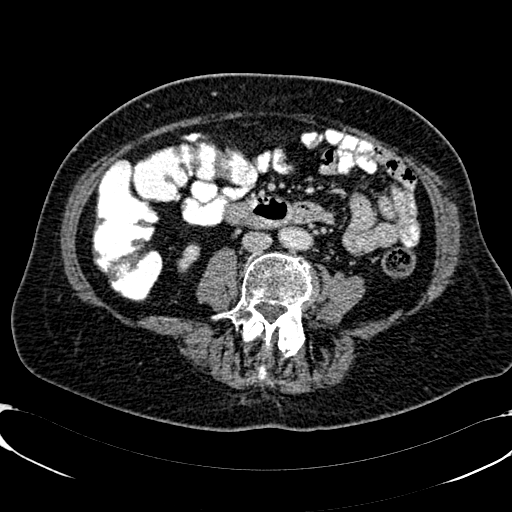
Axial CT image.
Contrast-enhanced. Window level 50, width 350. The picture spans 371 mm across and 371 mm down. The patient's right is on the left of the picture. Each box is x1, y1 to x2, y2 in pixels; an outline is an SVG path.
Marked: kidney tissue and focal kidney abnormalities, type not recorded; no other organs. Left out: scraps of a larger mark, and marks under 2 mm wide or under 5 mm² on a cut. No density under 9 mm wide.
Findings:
Right kidney tissue: outline M190 244H199L200 245L201 247L200 257L185 273H178L175 270V261L182 251Z, at the level of its lower pole. No left kidney on this image.
The right kidney shows no marked focal abnormality here.